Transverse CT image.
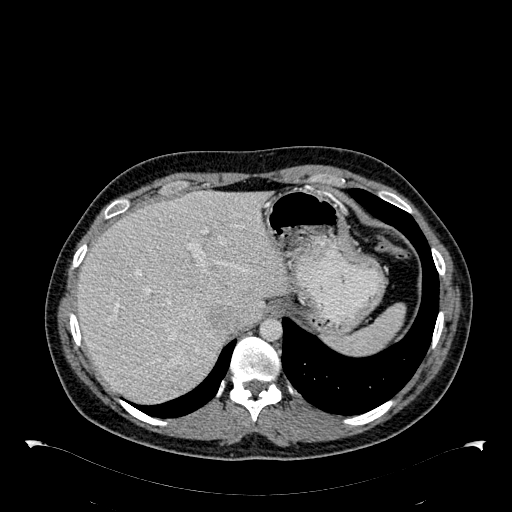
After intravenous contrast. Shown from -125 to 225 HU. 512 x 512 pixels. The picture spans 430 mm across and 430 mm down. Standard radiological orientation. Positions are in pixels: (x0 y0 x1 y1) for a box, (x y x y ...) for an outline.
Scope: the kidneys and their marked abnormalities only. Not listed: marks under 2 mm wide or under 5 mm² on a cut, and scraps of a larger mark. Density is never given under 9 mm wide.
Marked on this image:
This slice is about 3 cm above the level of the kidneys and shows no kidney.